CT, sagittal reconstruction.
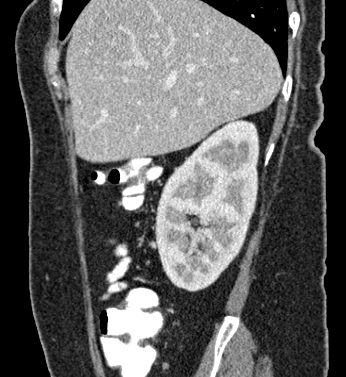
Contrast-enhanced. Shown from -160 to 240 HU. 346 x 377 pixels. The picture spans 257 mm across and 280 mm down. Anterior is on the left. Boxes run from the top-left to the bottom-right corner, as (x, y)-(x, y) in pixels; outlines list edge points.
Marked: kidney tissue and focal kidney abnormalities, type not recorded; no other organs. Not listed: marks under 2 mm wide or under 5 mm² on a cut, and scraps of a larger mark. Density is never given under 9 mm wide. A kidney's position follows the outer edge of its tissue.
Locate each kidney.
The right renal parenchyma is at (153, 118)-(262, 294).
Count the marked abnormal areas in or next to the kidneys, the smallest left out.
None.
No lesion is recorded in the right kidney on this cut.